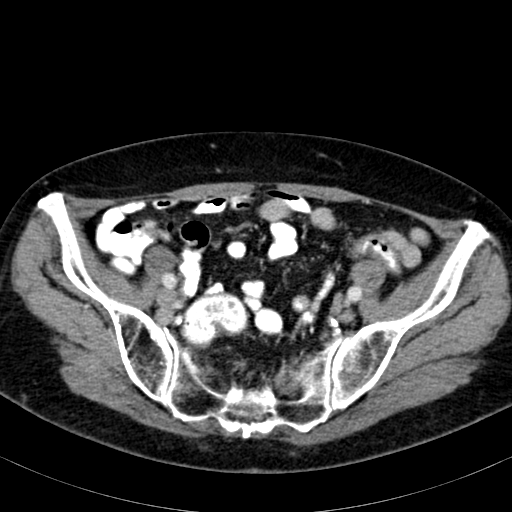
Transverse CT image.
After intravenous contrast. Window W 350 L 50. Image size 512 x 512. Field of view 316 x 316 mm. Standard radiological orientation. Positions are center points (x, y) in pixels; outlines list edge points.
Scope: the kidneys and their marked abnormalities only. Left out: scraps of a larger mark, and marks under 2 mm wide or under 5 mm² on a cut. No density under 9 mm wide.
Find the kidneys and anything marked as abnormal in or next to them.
This slice is about 10 cm below the level of the kidneys and shows no kidney.